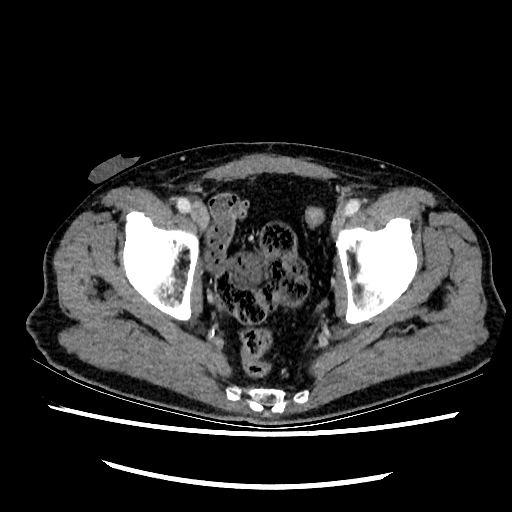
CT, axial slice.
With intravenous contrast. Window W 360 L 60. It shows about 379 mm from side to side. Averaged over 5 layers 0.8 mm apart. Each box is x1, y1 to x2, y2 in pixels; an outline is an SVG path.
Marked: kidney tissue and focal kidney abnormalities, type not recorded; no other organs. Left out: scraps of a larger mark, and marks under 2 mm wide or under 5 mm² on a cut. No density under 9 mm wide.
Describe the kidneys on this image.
No kidney is on this slice, which lies roughly 15 cm below the level of the kidneys.